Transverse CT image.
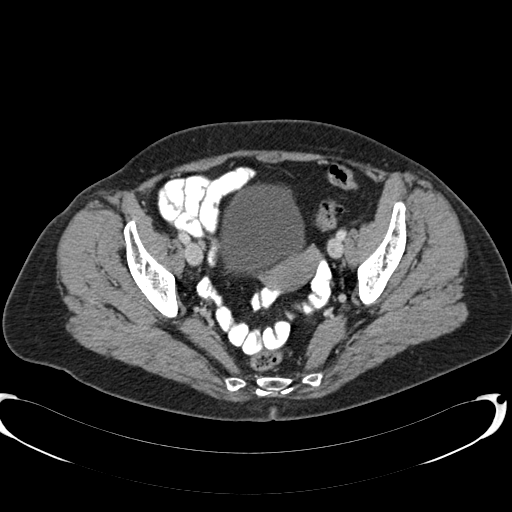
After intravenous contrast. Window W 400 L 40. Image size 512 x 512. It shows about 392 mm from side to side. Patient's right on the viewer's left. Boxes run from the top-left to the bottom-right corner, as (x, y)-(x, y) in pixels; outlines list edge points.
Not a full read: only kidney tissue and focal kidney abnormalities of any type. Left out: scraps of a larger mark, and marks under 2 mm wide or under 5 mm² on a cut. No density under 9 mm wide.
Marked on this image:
This slice is about 12 cm below the level of the kidneys and shows no kidney.